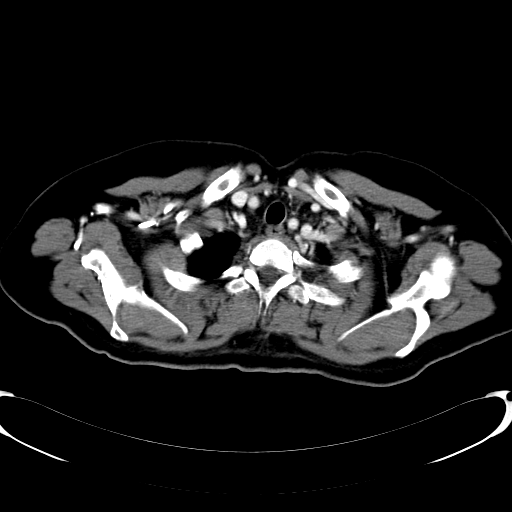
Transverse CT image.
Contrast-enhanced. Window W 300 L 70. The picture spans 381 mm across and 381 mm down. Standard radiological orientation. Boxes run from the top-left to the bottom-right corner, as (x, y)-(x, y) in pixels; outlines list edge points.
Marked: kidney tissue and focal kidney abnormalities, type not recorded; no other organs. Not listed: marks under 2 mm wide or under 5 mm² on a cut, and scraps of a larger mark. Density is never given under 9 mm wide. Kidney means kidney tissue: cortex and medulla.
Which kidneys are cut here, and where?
This slice is about 20 cm above the level of the kidneys and shows no kidney.
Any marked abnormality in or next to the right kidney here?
No.
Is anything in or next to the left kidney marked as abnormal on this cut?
No.